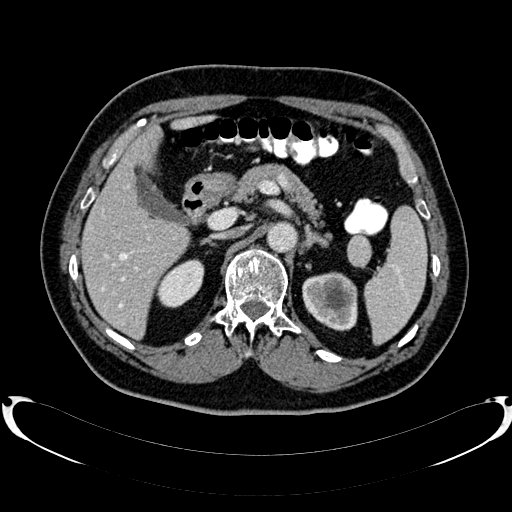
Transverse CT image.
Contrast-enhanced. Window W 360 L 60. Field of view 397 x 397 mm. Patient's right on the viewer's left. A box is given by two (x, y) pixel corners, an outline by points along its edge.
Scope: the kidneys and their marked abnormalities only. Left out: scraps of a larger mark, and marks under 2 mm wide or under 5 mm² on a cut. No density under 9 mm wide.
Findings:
Right kidney (157, 259)-(205, 308); the slice crosses its upper pole. Left kidney (300, 271)-(359, 332); the slice crosses its upper pole.
No focal abnormality is marked in either kidney on this image.